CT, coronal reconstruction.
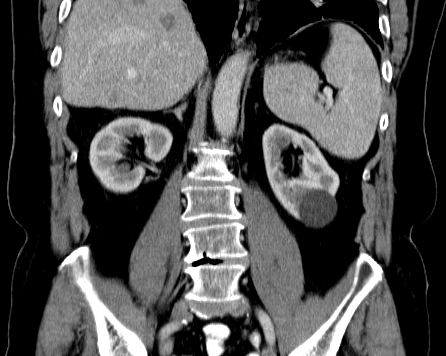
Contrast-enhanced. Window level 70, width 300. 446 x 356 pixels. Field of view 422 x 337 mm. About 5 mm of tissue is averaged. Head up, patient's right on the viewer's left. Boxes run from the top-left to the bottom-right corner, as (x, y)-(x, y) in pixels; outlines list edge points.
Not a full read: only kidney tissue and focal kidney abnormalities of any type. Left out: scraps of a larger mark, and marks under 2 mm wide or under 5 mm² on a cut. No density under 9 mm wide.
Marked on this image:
The right renal parenchyma is at (88, 115)-(174, 195). Left kidney tissue: outline (276, 123) (284, 124) (307, 136) (318, 147) (330, 167) (338, 174) (340, 179) (336, 196) (331, 196) (325, 189) (313, 189) (308, 191) (297, 204) (300, 219) (289, 213) (275, 196) (267, 176) (262, 140) (264, 133) (268, 127).
| Finding and side | Description | Size on this cut | Attenuation | Position |
|---|---|---|---|---|
| focal abnormality, left kidney | lateral lower pole | 40 mm | attenuation near 5 HU, close to water in density | outline (311, 189) (326, 189) (336, 199) (336, 216) (328, 225) (319, 229) (307, 227) (302, 223) (298, 214) (298, 201) (308, 190) |
The right kidney shows no marked focal abnormality here.